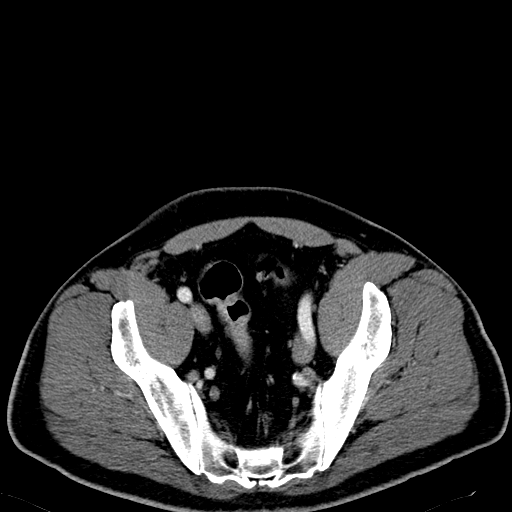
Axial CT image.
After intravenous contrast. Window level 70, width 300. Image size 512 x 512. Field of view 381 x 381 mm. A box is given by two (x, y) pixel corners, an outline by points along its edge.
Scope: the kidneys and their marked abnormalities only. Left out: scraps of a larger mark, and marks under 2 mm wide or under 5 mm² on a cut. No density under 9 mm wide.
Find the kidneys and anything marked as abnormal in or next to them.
No kidney is on this slice, which lies roughly 14 cm below the level of the kidneys.